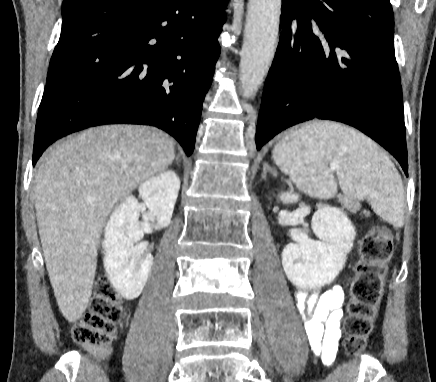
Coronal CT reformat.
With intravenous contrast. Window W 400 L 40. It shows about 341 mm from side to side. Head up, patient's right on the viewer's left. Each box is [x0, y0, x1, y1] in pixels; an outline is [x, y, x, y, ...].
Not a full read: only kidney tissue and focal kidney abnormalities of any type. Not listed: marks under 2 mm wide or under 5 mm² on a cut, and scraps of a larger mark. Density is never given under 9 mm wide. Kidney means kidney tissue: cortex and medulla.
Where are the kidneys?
Right kidney tissue: in two parts, outline [132, 195, 136, 198, 138, 203, 139, 226, 143, 236, 133, 244, 140, 252, 151, 253, 153, 256, 149, 277, 141, 294, 136, 298, 129, 298, 125, 295, 116, 293, 115, 285, 112, 283, 110, 279, 110, 274, 105, 269, 104, 261, 104, 246, 107, 226, 112, 219, 111, 217, 117, 213, 117, 208, 121, 206, 126, 197] and outline [171, 172, 174, 173, 180, 180, 180, 188, 174, 207, 171, 210, 171, 219, 167, 225, 160, 226, 156, 222, 154, 217, 147, 216, 148, 206, 141, 196, 141, 188, 155, 175]. Left kidney tissue: in two parts, [276, 193, 299, 204] and outline [319, 204, 326, 204, 334, 209, 339, 209, 343, 212, 347, 217, 347, 221, 355, 229, 355, 237, 352, 240, 352, 248, 348, 252, 347, 259, 340, 274, 320, 288, 302, 288, 295, 284, 286, 274, 282, 262, 283, 250, 289, 243, 300, 241, 318, 241, 320, 240, 316, 236, 315, 231, 312, 228, 312, 219, 314, 212, 318, 209].
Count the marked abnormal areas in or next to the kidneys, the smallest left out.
None.
No focal abnormality is recorded in either kidney on this cut.